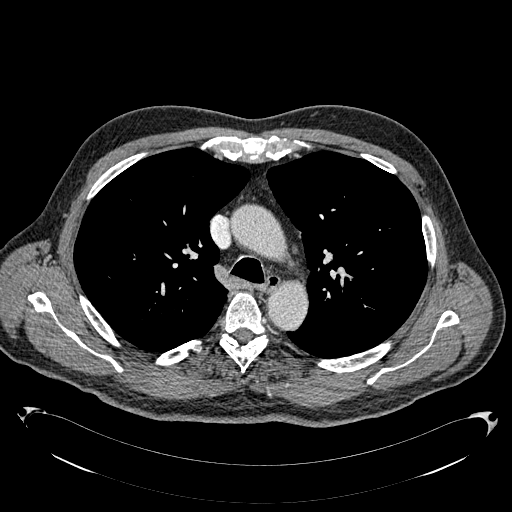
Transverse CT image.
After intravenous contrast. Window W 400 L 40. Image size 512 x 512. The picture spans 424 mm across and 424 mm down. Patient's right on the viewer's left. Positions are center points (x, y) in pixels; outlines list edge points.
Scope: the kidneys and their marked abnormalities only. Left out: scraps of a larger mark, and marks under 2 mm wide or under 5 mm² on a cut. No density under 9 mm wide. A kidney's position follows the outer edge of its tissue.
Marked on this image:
This slice is about 19 cm above the level of the kidney and shows no kidney.